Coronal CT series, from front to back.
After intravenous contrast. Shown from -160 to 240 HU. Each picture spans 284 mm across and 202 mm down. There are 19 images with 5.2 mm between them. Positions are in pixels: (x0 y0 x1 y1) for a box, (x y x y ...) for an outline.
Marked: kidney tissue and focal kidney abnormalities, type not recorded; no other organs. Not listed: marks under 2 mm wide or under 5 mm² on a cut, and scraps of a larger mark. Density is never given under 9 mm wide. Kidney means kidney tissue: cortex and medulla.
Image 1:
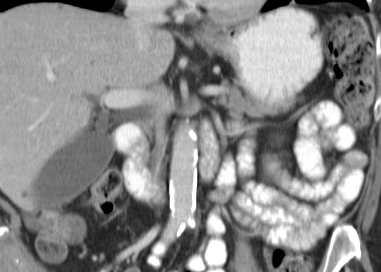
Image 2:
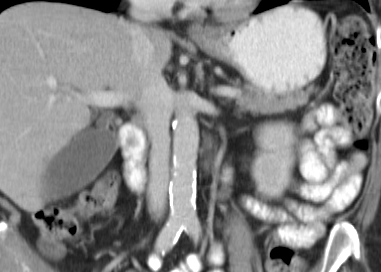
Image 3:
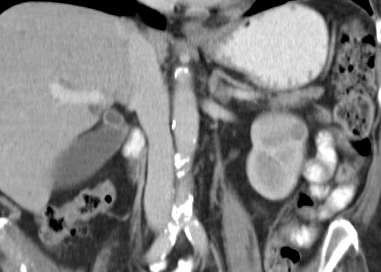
The left kidney comes into view on image 1. Image 1: left kidney (265 160 279 180). The left kidney has an abnormality of 10 x 9 mm, anterior part, at the junction of the lower pole and mid portion, on images 2 to 3, widest on image 3 at (292 125 308 140).
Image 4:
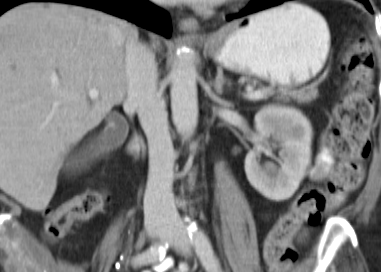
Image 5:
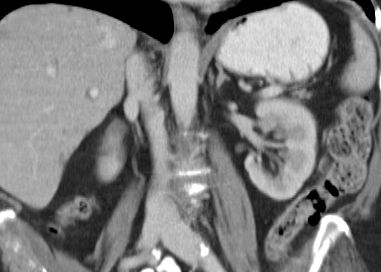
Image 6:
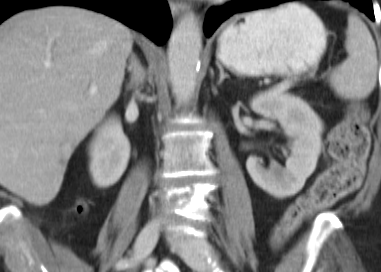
Right kidney: first seen on image 5. On image 4, left kidney (243 103 314 204).
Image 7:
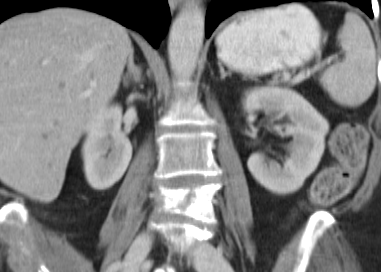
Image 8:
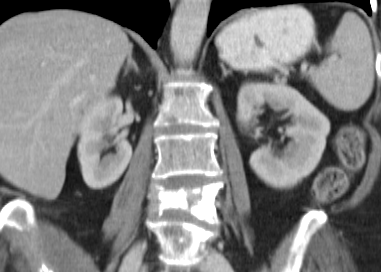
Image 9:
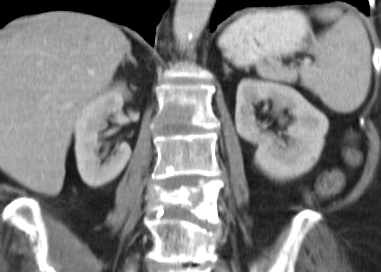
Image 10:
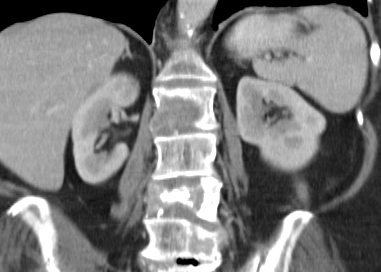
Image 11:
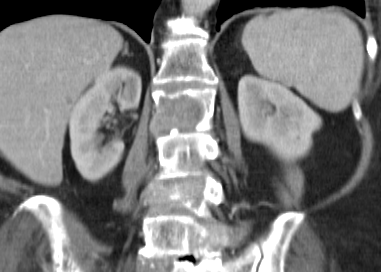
On image 11, right kidney (68 65 143 183) and left kidney (236 73 324 162).
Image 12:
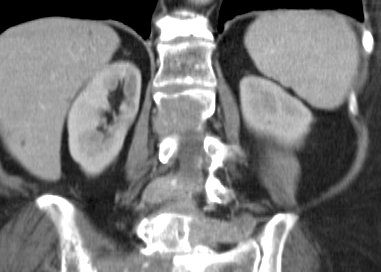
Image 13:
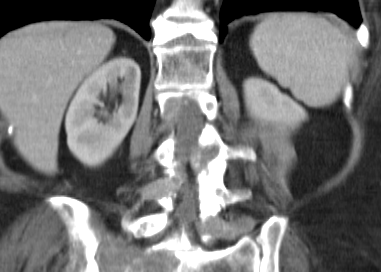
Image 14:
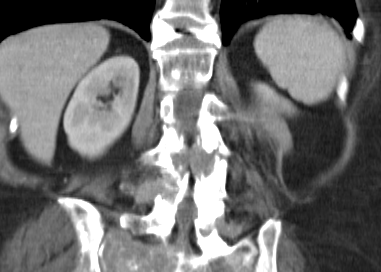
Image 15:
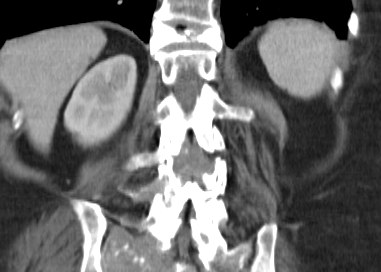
On image 15, right kidney (62 52 139 148). Images 12 to 15: no abnormality recorded. Left kidney: last seen on image 14.
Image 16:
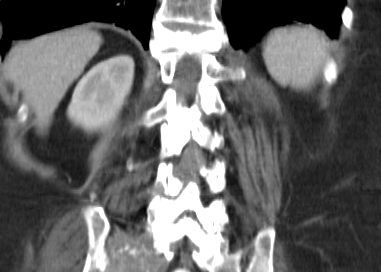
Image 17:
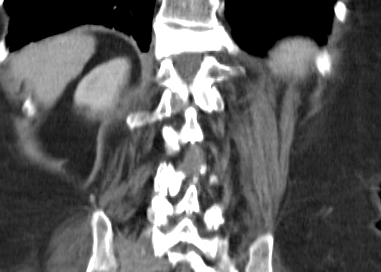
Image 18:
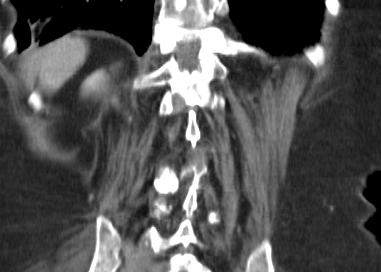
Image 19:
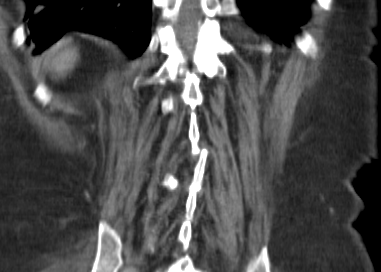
On image 17, right kidney (72 56 133 119). Images 16 to 19: no abnormality recorded. Right kidney: last seen on image 18.
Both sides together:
Right kidney: about 11.5 cm long, about 130 mL of kidney tissue.
Left kidney: about 11 cm long, about 150 mL of kidney tissue, one marked abnormality.